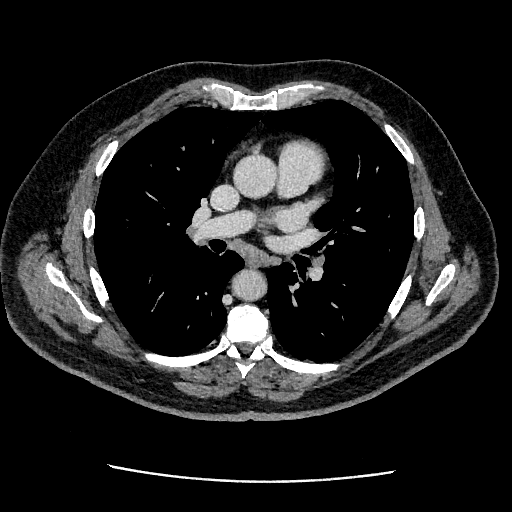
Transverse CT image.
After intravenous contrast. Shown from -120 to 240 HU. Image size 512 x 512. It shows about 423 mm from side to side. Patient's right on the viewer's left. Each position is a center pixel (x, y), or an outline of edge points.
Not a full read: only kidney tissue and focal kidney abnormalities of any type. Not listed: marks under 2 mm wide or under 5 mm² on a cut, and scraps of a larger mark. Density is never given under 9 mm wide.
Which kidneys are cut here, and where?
No kidney is on this slice, which lies roughly 14 cm above the level of the kidneys.
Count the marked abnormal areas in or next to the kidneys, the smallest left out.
None.